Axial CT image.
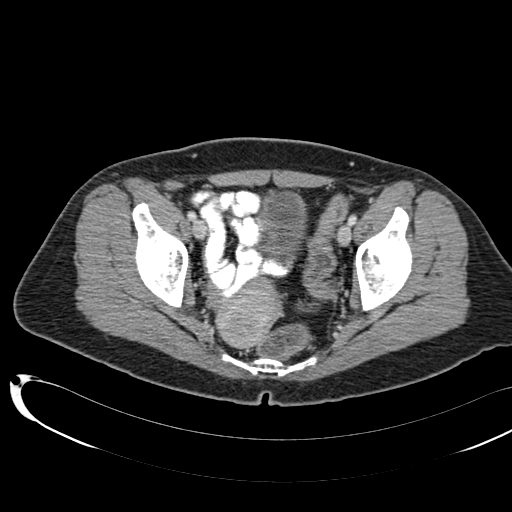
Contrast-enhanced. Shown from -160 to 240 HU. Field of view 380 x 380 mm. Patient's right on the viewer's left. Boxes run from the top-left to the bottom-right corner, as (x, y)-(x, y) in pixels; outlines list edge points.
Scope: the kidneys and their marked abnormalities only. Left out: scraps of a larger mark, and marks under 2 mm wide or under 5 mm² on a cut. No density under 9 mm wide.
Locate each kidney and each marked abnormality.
This slice is about 14 cm below the level of the kidneys and shows no kidney.